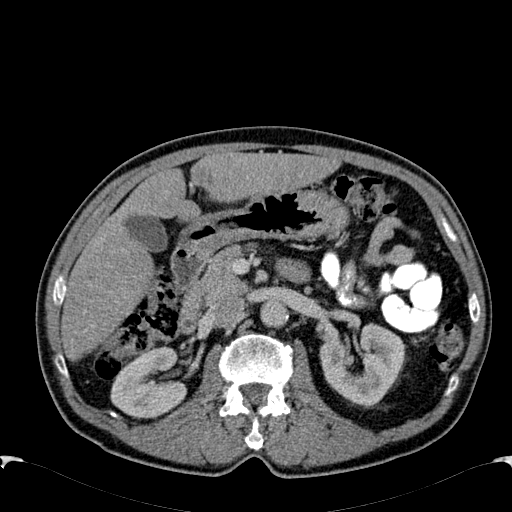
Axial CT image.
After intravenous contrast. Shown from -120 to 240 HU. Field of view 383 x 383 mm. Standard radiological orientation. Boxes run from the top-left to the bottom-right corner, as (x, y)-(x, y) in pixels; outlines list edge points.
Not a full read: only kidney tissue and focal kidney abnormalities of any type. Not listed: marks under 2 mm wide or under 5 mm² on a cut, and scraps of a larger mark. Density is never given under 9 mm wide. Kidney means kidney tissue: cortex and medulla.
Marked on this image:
The right renal parenchyma is at (109, 345)-(189, 420); the slice crosses its middle third. Left kidney tissue: (319, 323)-(406, 407), at the level of its middle third.
No focal abnormality is recorded in either kidney on this cut.